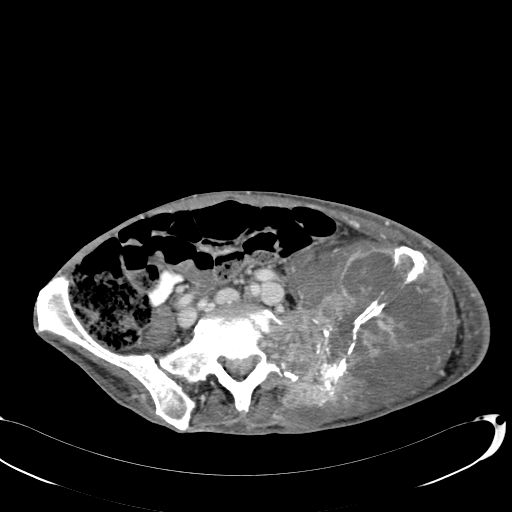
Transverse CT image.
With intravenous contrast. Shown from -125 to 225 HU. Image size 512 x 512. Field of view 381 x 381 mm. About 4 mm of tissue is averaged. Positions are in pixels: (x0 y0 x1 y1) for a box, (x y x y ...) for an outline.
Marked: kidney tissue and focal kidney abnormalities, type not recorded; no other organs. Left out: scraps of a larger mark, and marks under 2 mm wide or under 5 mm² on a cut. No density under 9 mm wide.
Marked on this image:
The slice lies below the level of the kidney, by less than 3 cm; no kidney tissue is cut.